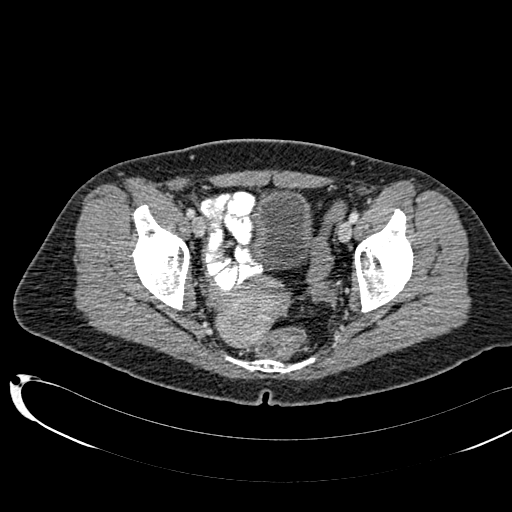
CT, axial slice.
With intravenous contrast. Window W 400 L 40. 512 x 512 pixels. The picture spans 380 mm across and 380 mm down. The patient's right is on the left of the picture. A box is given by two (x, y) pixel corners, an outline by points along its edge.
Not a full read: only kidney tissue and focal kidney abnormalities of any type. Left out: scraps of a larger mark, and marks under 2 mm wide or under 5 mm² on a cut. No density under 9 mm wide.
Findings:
No kidney is on this slice, which lies about 14 cm below the level of the kidneys.